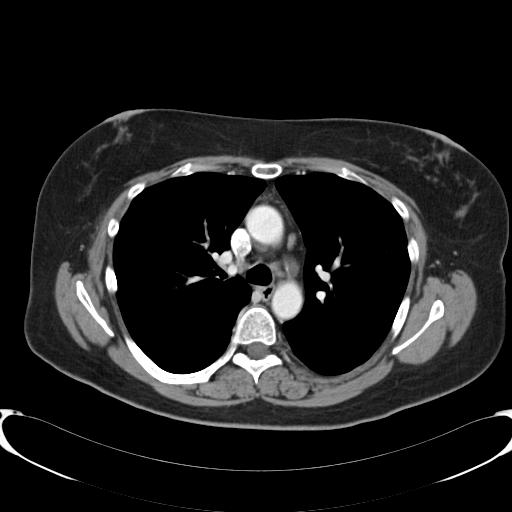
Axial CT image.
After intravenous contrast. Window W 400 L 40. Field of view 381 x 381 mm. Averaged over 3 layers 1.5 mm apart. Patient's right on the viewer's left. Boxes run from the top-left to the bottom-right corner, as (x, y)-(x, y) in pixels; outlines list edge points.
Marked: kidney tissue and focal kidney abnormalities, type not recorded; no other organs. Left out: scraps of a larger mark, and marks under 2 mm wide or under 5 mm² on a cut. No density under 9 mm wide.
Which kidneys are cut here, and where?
No kidney is on this slice, which lies roughly 18 cm above the level of the kidneys.
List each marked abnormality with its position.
None.